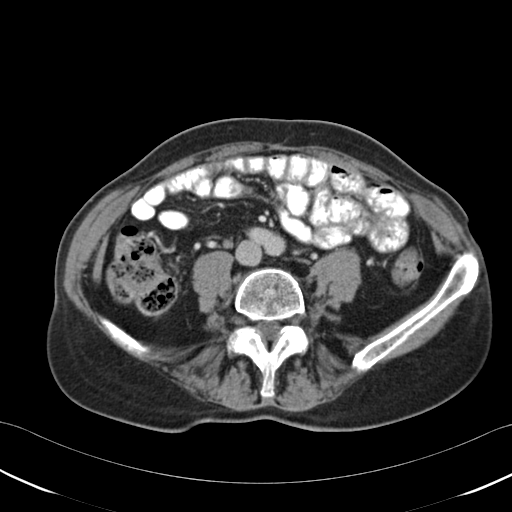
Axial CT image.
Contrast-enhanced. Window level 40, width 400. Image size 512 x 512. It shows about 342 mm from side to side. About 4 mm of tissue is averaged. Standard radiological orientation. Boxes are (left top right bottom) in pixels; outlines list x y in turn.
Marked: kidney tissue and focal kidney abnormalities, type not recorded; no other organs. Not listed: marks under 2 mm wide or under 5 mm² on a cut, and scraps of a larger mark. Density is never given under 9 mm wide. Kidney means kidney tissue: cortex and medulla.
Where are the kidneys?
No kidney is on this slice, which lies less than 3 cm below the level of the kidneys.
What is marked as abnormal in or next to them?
None.